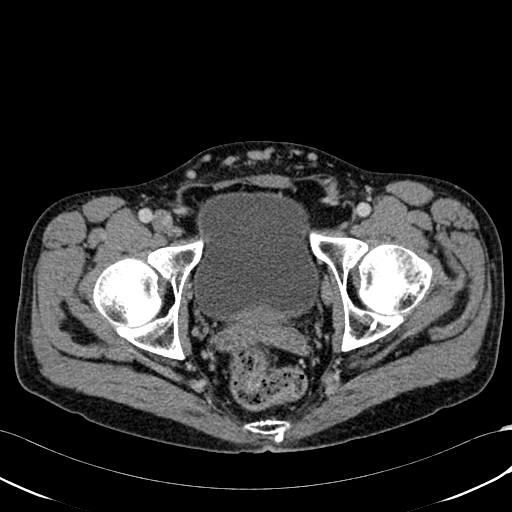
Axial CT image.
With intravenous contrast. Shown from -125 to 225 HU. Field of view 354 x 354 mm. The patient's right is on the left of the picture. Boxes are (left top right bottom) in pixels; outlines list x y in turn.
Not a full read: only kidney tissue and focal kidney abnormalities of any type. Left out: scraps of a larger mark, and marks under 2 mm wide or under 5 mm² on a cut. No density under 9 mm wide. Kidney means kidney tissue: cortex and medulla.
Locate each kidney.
This slice is about 16 cm below the level of the kidneys and shows no kidney.
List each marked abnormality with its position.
None.